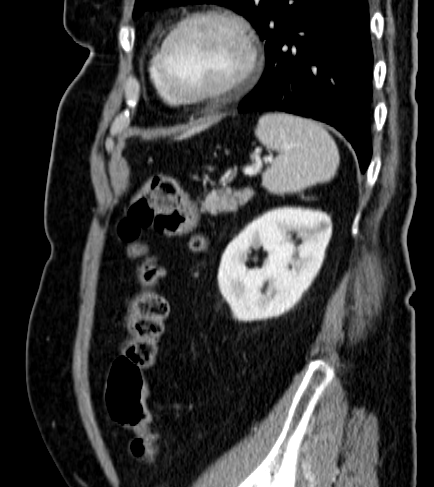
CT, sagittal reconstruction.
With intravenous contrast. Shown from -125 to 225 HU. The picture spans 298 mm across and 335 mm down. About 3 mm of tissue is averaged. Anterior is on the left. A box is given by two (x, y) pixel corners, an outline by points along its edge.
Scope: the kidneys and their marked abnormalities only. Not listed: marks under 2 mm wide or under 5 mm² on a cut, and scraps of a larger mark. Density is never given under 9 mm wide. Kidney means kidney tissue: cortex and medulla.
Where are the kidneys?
Left kidney (216, 205)-(335, 323).
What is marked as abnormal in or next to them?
Lesion of the left kidney, at (318, 222)-(328, 230); only its edge is cut here.